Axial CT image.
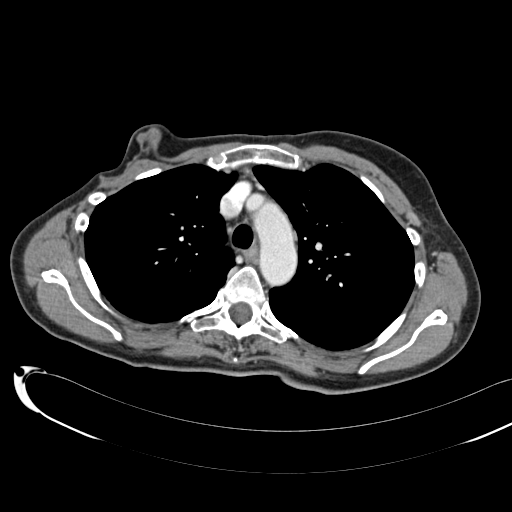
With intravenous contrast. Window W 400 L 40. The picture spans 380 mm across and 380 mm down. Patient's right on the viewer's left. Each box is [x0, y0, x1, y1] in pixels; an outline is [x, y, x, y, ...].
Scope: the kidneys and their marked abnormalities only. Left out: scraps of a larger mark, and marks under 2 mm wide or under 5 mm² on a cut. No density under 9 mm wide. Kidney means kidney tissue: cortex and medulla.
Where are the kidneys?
This slice is roughly 17 cm above the level of the kidneys and shows no kidney.
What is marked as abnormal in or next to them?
None.